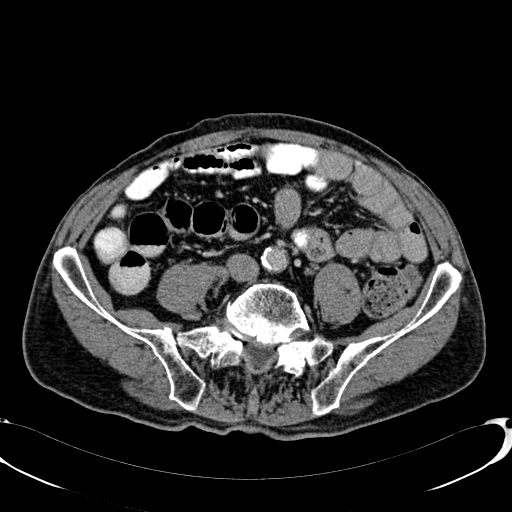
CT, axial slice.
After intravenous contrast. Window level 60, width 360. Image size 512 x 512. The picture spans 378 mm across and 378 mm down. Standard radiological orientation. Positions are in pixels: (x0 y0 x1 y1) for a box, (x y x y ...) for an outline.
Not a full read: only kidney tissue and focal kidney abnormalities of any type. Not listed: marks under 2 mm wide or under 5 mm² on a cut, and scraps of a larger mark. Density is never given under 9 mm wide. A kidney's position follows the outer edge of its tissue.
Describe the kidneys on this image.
The slice lies below the level of the kidneys, by less than 3 cm; no kidney tissue is cut.